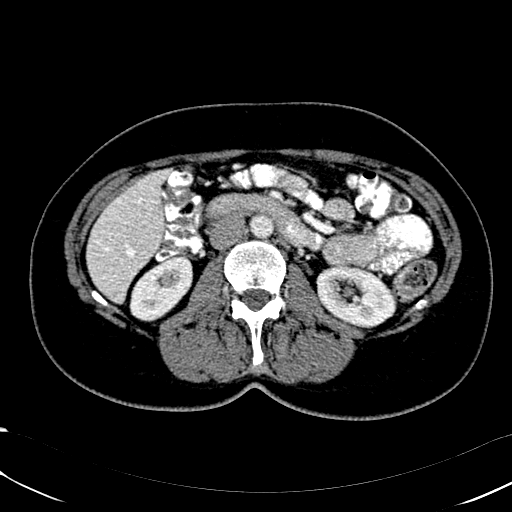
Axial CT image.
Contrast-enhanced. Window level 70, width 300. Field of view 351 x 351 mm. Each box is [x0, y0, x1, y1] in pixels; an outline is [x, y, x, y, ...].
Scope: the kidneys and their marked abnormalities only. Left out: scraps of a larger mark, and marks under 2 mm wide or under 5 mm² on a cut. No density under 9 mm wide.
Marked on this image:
Right kidney tissue: outline [177, 257, 187, 258, 190, 261, 191, 267, 193, 268, 193, 279, 191, 280, 191, 284, 187, 292, 181, 297, 177, 305, 171, 311, 167, 312, 163, 317, 153, 319, 152, 321, 146, 321, 145, 319, 134, 317, 133, 313, 131, 312, 131, 299, 133, 298, 134, 287, 139, 282, 141, 277, 147, 271, 157, 267, 159, 264, 167, 260, 168, 258], cut through its lower pole. Left kidney tissue: outline [334, 267, 362, 268, 363, 270, 369, 271, 374, 276, 378, 277, 387, 286, 388, 291, 391, 293, 392, 298, 394, 299, 394, 314, 381, 324, 376, 325, 375, 327, 360, 327, 359, 325, 350, 324, 349, 322, 343, 321, 342, 319, 337, 318, 331, 314, 325, 308, 324, 304, 319, 298, 318, 276, 322, 271].
No focal abnormality is recorded in either kidney on this cut.